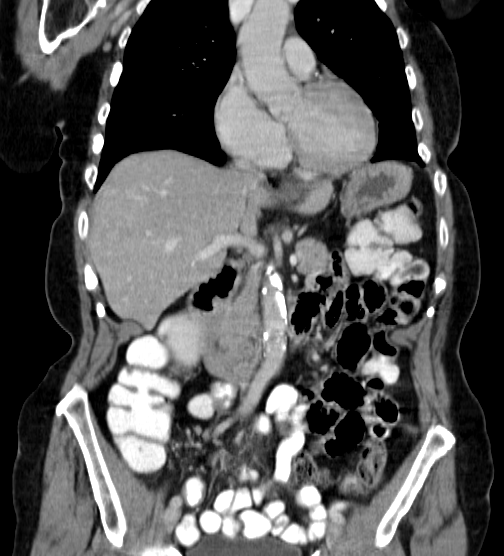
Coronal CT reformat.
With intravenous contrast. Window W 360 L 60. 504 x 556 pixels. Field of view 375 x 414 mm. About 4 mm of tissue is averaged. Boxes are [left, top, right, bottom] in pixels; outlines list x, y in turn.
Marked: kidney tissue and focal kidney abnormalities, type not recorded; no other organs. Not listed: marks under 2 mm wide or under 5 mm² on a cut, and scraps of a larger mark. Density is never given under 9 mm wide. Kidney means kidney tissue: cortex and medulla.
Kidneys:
The right renal parenchyma is at [167, 310, 206, 369]. No left kidney on this image.
No focal abnormality is recorded in the right kidney on this cut.